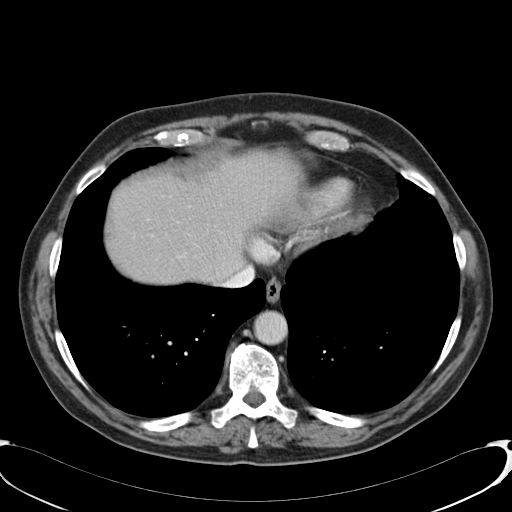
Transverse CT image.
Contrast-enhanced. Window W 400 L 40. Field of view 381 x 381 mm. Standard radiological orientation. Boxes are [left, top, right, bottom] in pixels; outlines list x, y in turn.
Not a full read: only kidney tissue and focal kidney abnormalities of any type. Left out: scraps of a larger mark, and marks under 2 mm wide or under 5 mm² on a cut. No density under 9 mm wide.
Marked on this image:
No kidney is on this slice, which lies about 8 cm above the level of the kidneys.